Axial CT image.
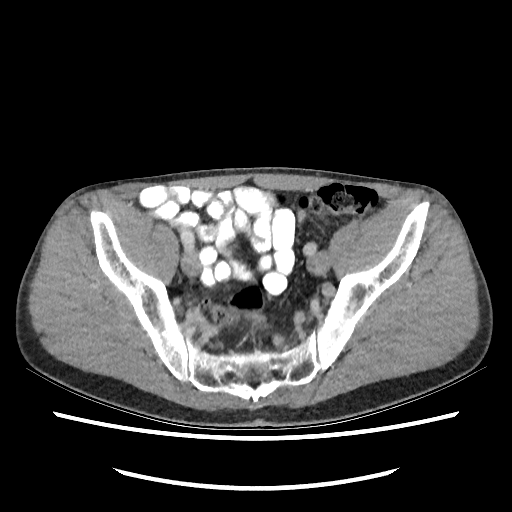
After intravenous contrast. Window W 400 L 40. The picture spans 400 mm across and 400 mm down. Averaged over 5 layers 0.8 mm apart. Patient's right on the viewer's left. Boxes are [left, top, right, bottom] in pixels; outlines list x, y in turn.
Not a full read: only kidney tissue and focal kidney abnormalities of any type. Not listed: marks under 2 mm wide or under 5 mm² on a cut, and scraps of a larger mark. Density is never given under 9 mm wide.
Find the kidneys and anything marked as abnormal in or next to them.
This slice is about 13 cm below the level of the kidneys and shows no kidney.